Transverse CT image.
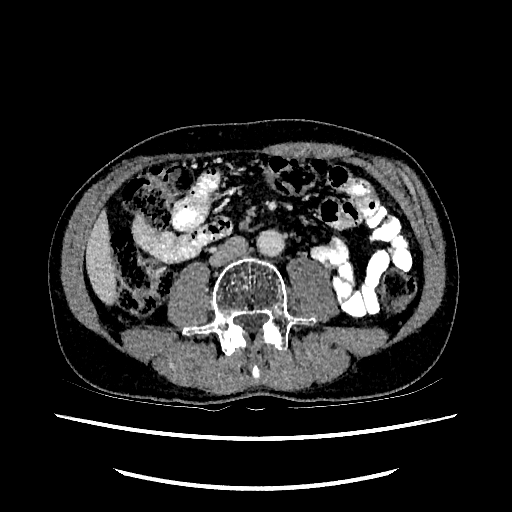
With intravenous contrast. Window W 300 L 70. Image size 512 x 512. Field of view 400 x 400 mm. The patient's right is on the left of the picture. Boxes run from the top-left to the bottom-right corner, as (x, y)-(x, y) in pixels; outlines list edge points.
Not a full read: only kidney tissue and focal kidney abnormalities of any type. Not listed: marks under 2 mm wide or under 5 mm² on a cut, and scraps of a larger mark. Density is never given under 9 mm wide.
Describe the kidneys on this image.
This slice is less than 3 cm below the level of the kidneys and shows no kidney.